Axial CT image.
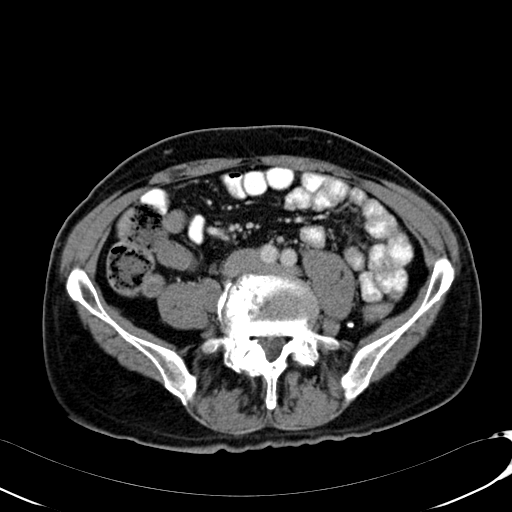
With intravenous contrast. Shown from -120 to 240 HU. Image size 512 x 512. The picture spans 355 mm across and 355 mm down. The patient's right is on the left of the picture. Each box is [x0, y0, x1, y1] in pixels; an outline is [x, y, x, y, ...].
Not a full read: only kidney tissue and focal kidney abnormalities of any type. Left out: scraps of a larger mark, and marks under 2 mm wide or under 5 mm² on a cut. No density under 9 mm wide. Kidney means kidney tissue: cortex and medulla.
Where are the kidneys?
This slice is roughly 3 cm below the level of the kidneys and shows no kidney.
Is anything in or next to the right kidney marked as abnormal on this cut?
No.
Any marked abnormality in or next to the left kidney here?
No.